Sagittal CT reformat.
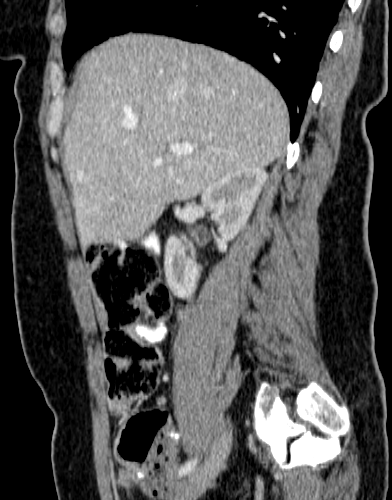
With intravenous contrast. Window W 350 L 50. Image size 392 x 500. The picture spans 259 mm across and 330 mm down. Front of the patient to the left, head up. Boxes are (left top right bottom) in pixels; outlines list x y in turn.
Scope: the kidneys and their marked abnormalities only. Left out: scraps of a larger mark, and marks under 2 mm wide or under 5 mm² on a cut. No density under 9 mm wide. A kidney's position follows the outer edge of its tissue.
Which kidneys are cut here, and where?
Right kidney tissue: in two parts, outline (172 236 176 236 181 240 189 260 198 264 200 272 197 274 196 288 193 292 193 297 188 300 186 298 177 298 166 282 164 259 168 243) and outline (256 166 263 166 268 173 268 177 262 187 251 214 248 217 246 223 239 234 226 241 220 236 220 223 222 215 204 204 202 200 202 194 209 186 224 177 228 173 233 173 237 170 255 168).
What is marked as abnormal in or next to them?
No focal abnormality is marked in the right kidney on this image.